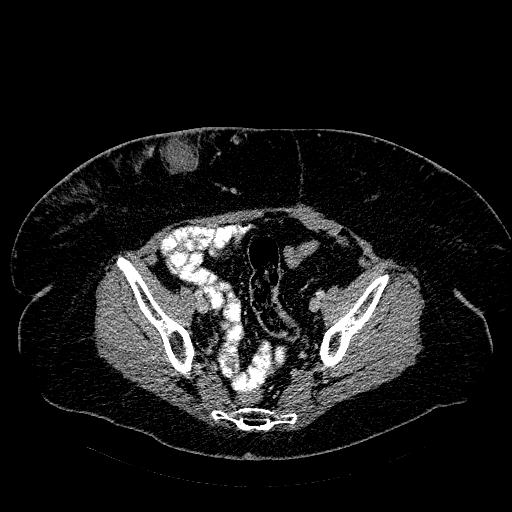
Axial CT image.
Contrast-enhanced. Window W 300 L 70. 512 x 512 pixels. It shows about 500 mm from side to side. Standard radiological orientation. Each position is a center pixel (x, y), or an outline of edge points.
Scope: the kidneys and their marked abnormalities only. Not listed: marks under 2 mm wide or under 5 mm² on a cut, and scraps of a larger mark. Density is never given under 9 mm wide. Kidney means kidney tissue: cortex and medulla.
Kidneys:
No kidney is on this slice, which lies roughly 14 cm below the level of the kidneys.